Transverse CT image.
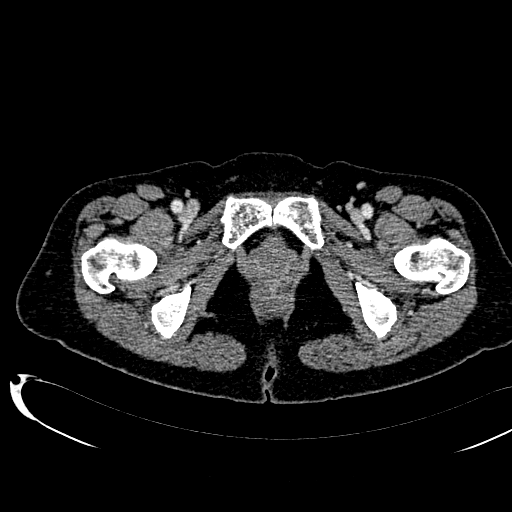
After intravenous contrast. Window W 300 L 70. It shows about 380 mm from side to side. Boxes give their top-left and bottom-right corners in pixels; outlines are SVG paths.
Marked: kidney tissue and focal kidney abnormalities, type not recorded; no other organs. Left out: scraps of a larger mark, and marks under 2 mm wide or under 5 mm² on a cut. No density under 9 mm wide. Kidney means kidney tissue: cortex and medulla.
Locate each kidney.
No kidney is on this slice, which lies about 19 cm below the level of the kidneys.
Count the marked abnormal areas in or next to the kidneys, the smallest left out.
None.